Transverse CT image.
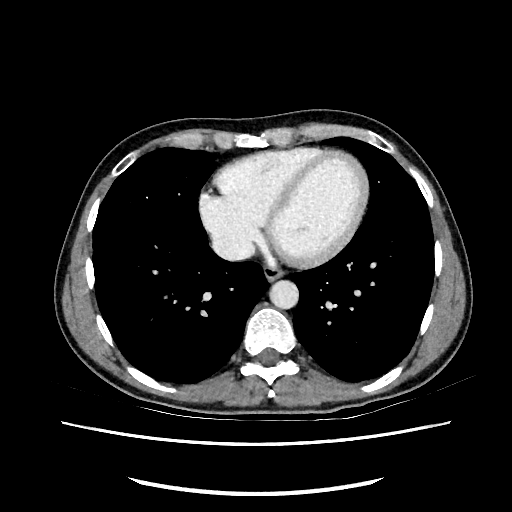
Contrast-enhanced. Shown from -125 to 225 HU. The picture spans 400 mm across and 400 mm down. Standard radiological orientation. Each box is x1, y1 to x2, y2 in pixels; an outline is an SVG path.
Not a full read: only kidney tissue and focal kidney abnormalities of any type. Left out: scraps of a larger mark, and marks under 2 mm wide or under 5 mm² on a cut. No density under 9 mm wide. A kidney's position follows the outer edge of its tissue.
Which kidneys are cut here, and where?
No kidney is on this slice, which lies about 9 cm above the level of the kidneys.
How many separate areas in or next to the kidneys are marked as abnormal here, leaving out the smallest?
None.